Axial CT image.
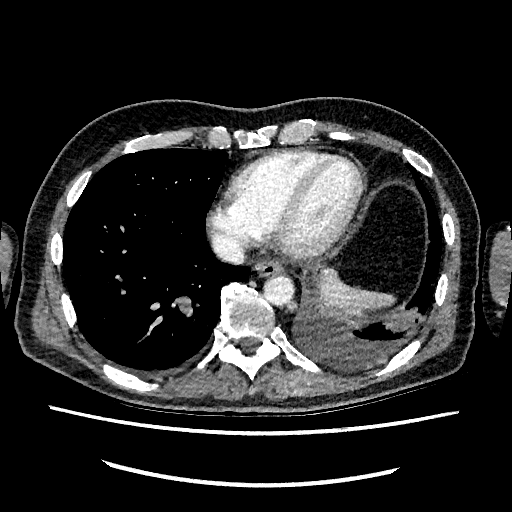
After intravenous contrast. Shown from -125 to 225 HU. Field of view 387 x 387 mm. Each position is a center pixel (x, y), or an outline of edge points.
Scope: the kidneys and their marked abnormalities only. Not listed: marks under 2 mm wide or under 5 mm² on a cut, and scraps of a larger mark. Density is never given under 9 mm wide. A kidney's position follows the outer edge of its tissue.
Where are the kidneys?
No kidney is on this slice, which lies roughly 8 cm above the level of the kidney.
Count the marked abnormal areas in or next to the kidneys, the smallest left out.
None.